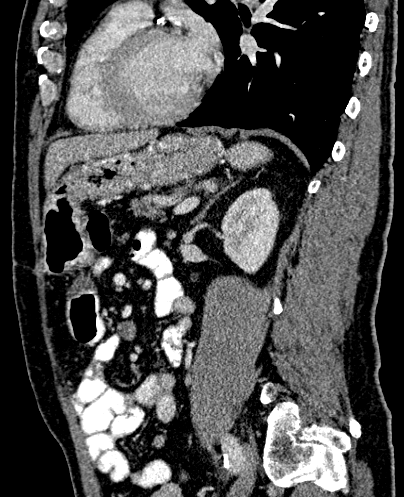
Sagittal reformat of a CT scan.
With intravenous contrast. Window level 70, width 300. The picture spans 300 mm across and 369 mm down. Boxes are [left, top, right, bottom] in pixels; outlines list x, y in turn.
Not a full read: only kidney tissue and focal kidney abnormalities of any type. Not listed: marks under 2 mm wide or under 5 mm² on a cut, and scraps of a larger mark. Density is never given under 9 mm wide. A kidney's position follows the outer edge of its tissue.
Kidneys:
Left kidney tissue: [220, 187, 280, 276].
The left kidney shows no marked lesion here.